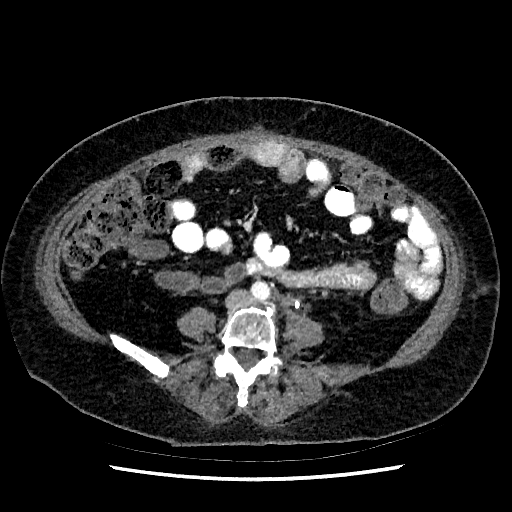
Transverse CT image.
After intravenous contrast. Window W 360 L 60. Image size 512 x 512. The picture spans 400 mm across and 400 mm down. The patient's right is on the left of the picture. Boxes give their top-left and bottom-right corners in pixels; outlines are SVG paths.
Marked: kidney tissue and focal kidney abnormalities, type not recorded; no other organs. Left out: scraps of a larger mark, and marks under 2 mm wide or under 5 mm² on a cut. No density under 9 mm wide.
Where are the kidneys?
The slice lies below the level of the kidneys, by less than 3 cm; no kidney tissue is cut.
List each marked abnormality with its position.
None.